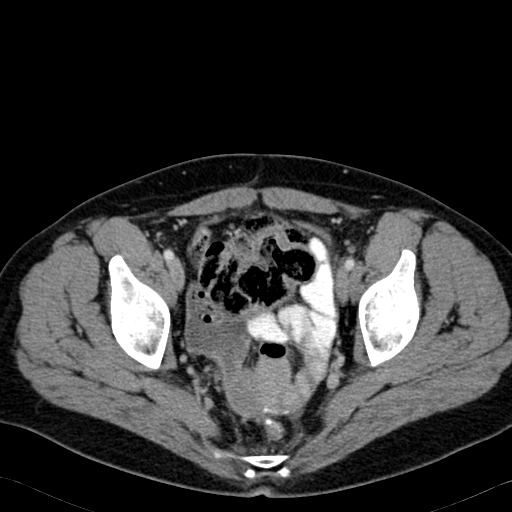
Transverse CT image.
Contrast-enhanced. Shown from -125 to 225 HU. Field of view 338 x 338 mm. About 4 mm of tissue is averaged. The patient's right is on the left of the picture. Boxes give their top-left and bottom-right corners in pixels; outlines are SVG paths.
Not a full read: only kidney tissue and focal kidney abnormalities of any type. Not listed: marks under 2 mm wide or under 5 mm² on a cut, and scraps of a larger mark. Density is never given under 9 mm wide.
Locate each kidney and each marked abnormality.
The slice lies below the level of the kidneys, by roughly 13 cm; no kidney tissue is cut.